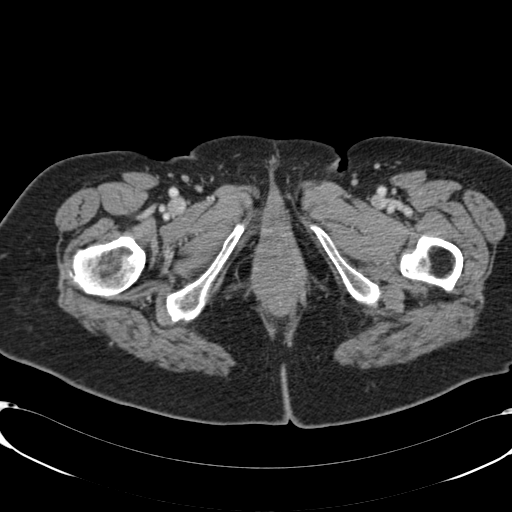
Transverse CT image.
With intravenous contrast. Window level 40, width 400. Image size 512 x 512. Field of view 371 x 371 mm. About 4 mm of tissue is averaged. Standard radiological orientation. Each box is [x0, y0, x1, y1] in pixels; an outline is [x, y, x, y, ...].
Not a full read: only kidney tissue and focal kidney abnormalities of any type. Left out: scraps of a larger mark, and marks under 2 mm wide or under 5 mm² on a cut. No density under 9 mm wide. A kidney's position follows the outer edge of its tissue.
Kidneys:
This slice is about 22 cm below the level of the kidneys and shows no kidney.